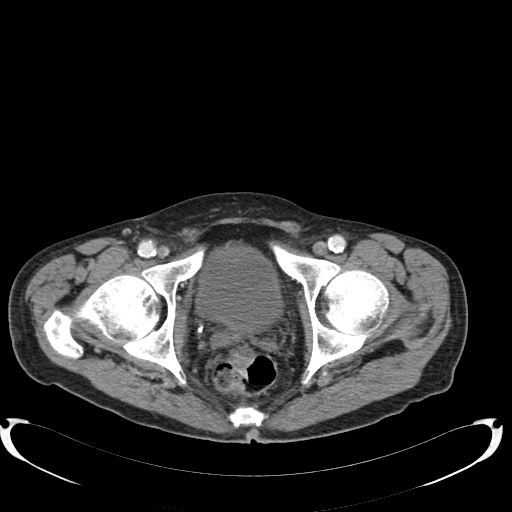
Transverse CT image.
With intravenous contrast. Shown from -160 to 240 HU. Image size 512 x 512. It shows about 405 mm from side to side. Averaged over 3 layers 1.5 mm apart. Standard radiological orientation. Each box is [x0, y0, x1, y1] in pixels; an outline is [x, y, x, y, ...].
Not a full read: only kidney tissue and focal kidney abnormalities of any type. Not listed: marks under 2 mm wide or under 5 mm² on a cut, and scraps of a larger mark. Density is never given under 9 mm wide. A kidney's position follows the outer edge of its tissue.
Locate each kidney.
The slice lies below the level of the kidney, by about 15 cm; no kidney tissue is cut.
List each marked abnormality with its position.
None.